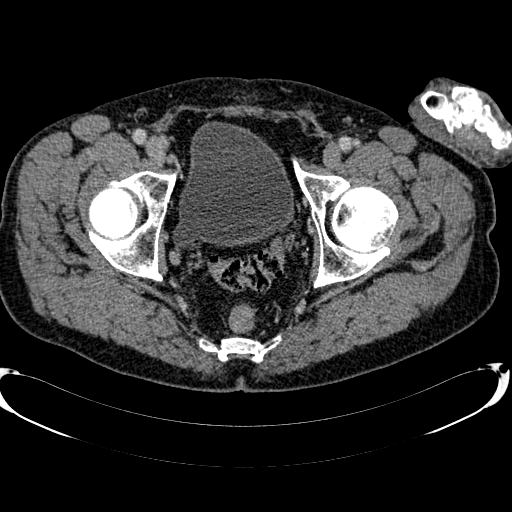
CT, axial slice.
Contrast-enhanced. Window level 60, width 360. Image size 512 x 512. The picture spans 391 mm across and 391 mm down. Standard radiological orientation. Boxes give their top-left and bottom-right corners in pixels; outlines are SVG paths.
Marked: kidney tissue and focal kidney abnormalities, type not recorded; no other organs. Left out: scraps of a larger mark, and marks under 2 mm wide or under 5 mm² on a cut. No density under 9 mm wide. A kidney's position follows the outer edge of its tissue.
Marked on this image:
The slice lies below the level of the kidneys, by roughly 15 cm; no kidney tissue is cut.